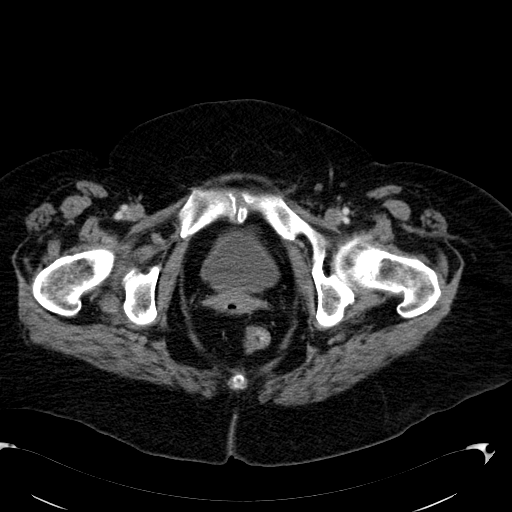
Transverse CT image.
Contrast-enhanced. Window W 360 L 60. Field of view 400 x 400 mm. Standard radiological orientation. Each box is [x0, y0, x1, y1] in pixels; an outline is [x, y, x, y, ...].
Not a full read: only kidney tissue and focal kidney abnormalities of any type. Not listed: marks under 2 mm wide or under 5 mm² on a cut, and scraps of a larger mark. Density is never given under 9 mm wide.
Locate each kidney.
This slice is about 19 cm below the level of the kidneys and shows no kidney.
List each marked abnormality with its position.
None.